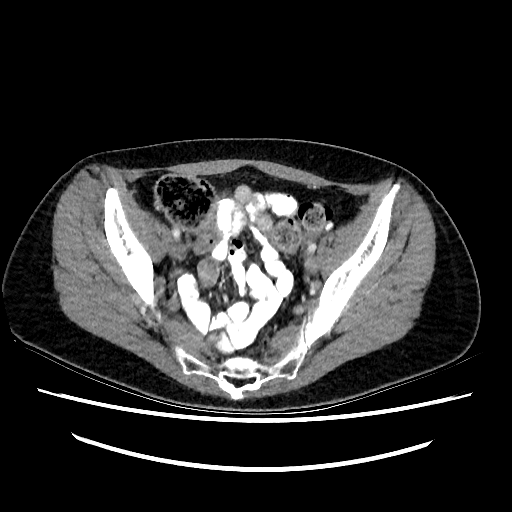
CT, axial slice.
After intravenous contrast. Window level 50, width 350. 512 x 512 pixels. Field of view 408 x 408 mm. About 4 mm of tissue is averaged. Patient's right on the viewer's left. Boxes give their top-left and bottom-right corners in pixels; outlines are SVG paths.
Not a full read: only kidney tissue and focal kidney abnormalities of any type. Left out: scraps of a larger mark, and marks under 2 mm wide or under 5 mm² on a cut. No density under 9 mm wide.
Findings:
No kidney is on this slice, which lies roughly 13 cm below the level of the kidneys.